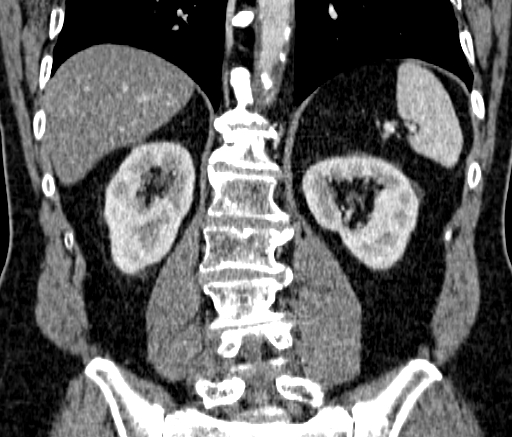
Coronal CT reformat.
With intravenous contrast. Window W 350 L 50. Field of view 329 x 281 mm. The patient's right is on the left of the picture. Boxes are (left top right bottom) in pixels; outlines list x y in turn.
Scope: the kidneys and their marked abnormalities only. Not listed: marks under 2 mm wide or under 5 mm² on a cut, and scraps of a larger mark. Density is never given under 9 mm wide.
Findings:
Right kidney tissue: (103 140 197 273). Left kidney tissue: (301 154 420 270).
No lesion is recorded in either kidney on this cut.